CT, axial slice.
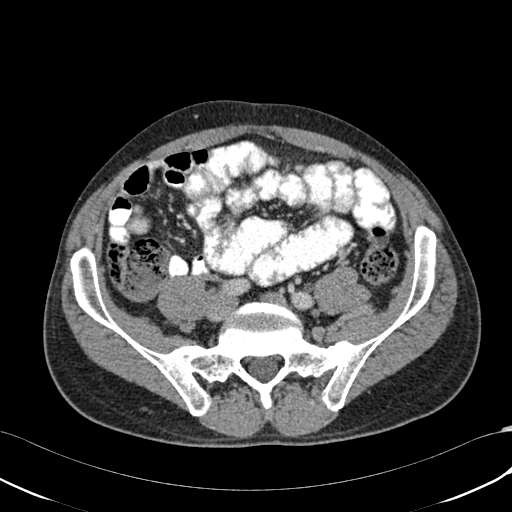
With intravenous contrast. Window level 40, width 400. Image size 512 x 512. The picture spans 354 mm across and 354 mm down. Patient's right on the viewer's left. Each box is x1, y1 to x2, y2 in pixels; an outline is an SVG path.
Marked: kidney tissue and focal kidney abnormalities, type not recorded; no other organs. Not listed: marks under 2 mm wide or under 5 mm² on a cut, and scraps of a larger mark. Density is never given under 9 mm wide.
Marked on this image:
The slice lies below the level of the kidneys, by about 6 cm; no kidney tissue is cut.